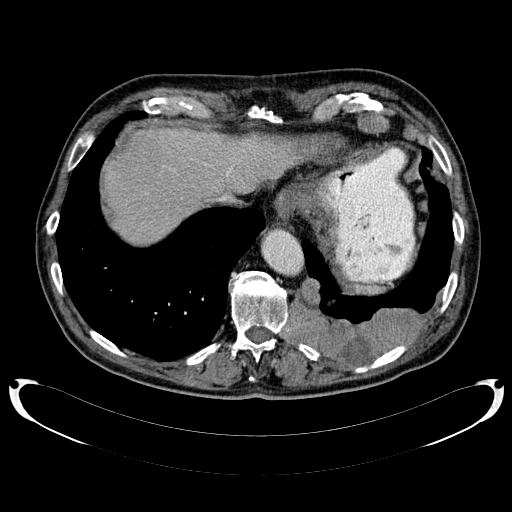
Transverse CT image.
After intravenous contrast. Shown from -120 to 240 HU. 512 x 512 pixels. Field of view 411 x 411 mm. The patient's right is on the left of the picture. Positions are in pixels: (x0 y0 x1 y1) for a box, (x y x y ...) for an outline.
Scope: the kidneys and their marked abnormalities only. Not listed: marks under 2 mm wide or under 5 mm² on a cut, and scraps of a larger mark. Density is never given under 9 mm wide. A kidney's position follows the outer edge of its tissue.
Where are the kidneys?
No kidney is on this slice, which lies roughly 4 cm above the level of the kidneys.
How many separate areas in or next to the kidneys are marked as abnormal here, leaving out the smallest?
None.